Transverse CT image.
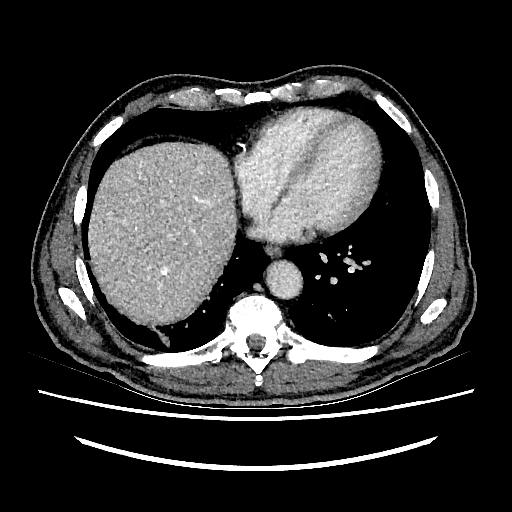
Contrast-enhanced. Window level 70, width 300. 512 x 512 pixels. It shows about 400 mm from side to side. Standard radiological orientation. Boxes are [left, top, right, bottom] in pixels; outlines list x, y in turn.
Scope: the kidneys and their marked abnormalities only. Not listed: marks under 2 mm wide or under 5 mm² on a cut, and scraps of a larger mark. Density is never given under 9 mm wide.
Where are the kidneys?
The slice lies above the level of the kidneys, by about 7 cm; no kidney tissue is cut.
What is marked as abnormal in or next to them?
None.